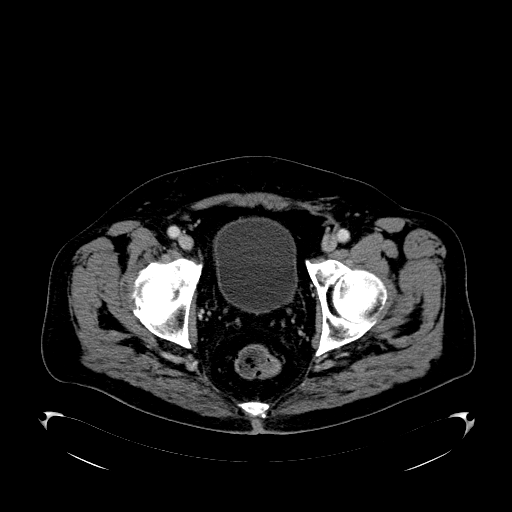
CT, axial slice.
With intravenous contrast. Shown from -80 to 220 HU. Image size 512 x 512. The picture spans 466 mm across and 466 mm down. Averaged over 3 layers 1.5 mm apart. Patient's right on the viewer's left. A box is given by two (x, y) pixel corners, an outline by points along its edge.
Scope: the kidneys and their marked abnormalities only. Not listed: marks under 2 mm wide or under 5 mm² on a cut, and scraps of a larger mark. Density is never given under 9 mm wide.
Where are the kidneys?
No kidney is on this slice, which lies about 19 cm below the level of the kidneys.
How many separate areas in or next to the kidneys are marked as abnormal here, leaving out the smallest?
None.